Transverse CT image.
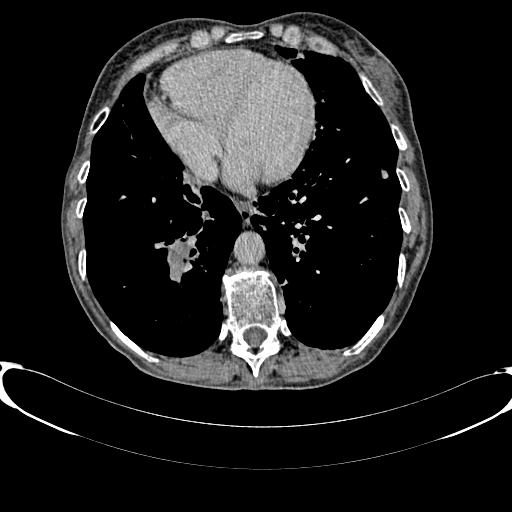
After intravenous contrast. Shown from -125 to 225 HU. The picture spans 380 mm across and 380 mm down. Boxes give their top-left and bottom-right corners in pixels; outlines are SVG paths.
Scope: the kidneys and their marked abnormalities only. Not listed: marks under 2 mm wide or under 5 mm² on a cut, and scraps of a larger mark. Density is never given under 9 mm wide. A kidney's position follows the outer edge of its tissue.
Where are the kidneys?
The slice lies above the level of the kidneys, by about 4 cm; no kidney tissue is cut.
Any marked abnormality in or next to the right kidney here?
No.
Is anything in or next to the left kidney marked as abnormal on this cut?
No.